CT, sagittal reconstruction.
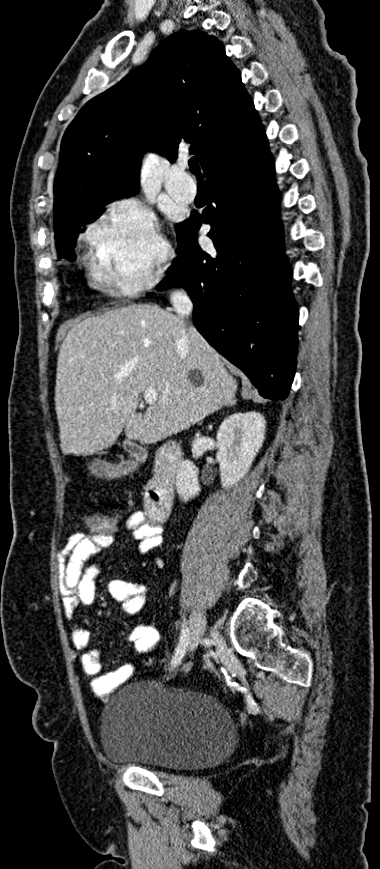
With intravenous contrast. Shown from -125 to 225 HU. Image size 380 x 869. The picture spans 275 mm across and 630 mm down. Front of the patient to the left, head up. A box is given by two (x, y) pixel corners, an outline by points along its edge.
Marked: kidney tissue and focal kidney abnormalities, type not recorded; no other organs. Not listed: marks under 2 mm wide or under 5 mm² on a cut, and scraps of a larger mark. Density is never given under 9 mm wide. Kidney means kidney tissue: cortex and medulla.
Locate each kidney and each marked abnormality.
Right kidney tissue: in two parts, outline (185, 459) (189, 459) (198, 467) (198, 482) (200, 487) (200, 492) (189, 503) (183, 503) (181, 501) (179, 494) (176, 492) (175, 486) (176, 476) (179, 470) (179, 467) and outline (238, 412) (261, 412) (265, 417) (266, 434) (264, 437) (264, 443) (256, 455) (256, 460) (246, 473) (245, 478) (231, 488) (223, 488) (220, 485) (222, 481) (220, 479) (221, 473) (217, 461) (216, 435) (222, 422) (228, 416).
The right kidney shows no marked focal abnormality here.